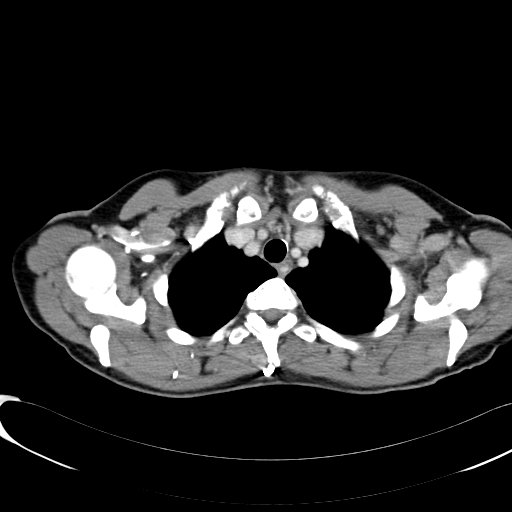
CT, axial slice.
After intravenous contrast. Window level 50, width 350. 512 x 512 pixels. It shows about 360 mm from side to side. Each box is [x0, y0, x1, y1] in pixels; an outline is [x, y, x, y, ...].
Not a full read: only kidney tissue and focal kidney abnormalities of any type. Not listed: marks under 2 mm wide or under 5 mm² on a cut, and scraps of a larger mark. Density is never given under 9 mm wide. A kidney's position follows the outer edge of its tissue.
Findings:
The slice lies above the level of the kidneys, by about 22 cm; no kidney tissue is cut.